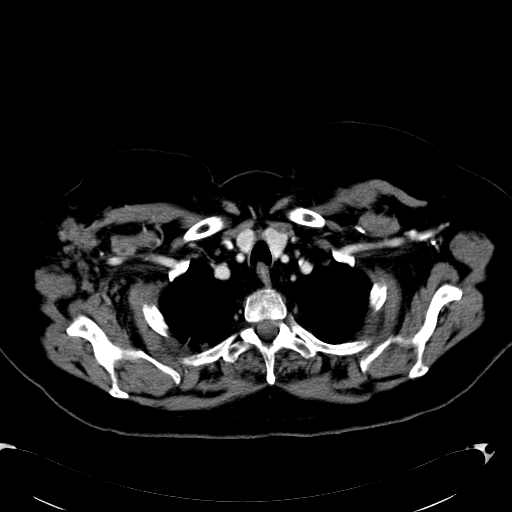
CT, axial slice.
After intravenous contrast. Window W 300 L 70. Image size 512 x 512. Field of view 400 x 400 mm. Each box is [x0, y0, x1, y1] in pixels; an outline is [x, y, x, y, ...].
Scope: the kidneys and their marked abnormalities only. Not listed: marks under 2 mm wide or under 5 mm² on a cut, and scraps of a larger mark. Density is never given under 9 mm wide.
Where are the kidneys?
This slice is about 23 cm above the level of the kidneys and shows no kidney.
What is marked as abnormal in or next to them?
None.